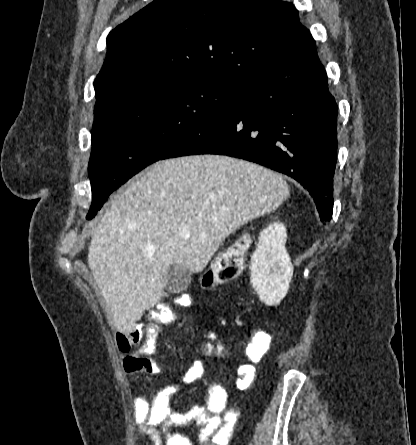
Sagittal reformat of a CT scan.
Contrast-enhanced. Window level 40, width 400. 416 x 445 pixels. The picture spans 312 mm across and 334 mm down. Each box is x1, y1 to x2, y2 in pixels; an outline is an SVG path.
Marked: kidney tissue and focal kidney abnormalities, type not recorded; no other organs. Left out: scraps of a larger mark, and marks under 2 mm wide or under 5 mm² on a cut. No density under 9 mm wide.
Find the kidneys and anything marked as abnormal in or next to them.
Right kidney tissue: outline M273 223H284L286 225L287 239L285 249L291 258L293 271L289 288L284 298L278 304L274 306H268L260 299V297L252 287L250 267L252 264V258L256 251L258 241L261 237L262 232L268 225Z.
The right kidney shows no marked lesion here.